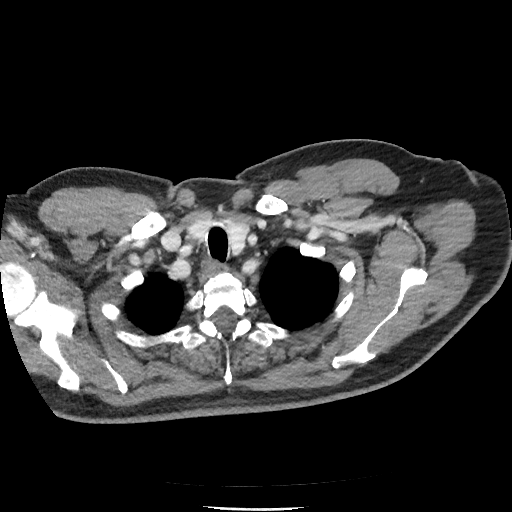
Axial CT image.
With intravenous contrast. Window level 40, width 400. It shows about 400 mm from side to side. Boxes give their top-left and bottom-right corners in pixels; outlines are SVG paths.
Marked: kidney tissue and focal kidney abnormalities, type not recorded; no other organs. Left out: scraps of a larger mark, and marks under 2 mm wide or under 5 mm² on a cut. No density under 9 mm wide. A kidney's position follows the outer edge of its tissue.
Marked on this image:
This slice is roughly 22 cm above the level of the kidney and shows no kidney.